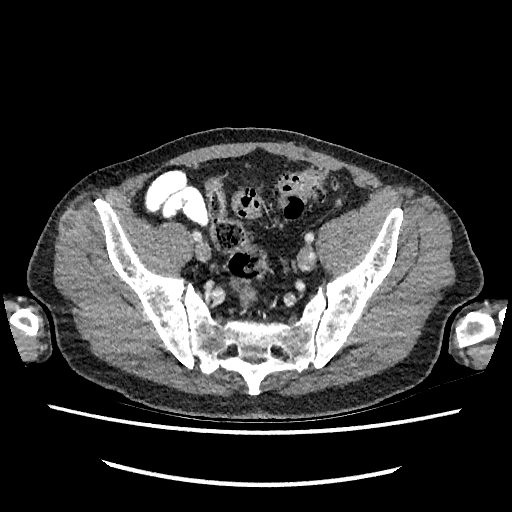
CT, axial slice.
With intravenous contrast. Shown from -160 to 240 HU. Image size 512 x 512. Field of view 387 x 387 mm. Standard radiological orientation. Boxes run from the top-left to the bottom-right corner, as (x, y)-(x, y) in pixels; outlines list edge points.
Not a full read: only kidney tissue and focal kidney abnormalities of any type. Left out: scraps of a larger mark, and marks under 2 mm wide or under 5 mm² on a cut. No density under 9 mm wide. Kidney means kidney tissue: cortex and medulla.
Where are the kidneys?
No kidney is on this slice, which lies about 12 cm below the level of the kidney.
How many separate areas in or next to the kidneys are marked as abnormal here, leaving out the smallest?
None.